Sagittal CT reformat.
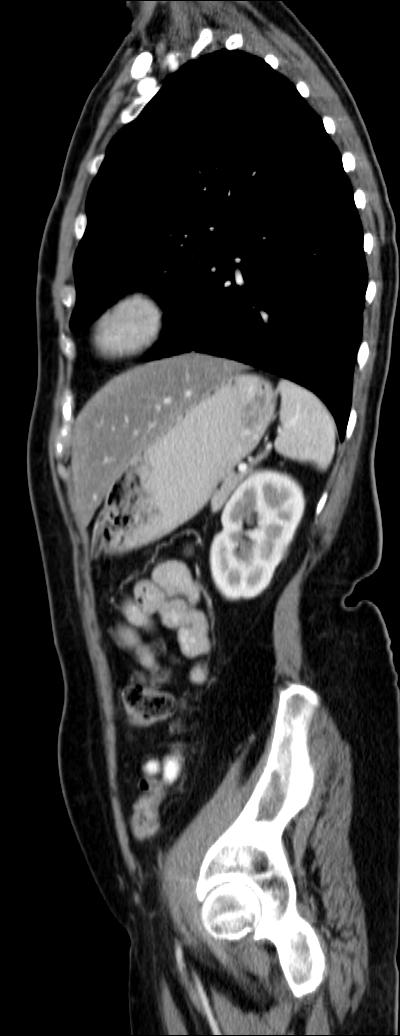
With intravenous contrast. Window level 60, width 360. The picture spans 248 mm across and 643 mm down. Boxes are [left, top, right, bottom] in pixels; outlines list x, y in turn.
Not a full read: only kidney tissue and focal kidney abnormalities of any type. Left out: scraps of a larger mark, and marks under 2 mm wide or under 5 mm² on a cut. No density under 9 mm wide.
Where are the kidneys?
The left renal parenchyma is at [208, 468, 306, 602].
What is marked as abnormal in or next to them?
- Left renal focal lesion, at [283, 546, 289, 558]; seen only at its margin on this cut.